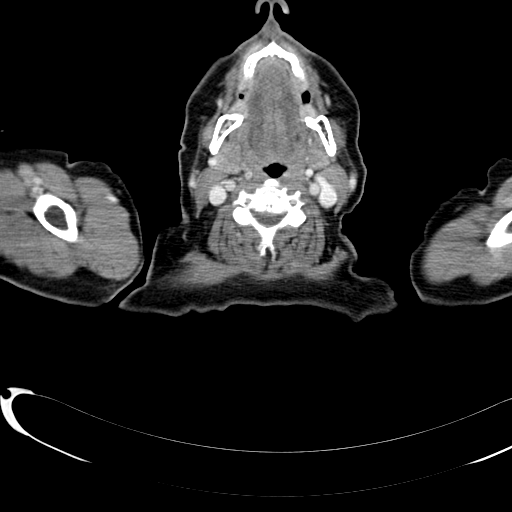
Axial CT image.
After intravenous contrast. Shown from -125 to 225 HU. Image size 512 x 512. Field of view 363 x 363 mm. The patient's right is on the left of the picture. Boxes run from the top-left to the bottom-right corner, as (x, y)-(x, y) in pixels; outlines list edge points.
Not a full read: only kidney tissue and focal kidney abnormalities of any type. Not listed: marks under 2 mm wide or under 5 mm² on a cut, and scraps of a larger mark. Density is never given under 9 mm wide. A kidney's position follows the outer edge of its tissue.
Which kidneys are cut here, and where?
No kidney is on this slice, which lies about 30 cm above the level of the kidneys.
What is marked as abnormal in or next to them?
None.